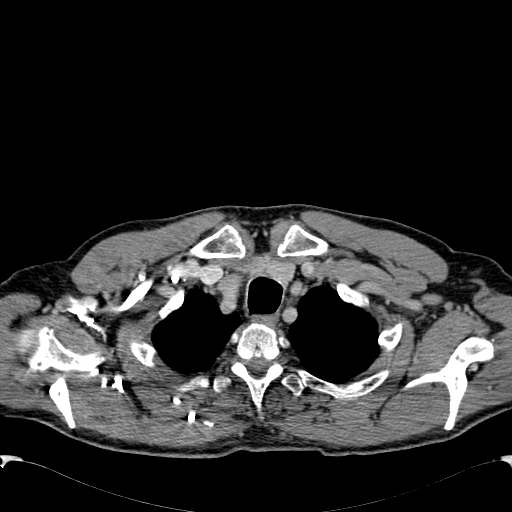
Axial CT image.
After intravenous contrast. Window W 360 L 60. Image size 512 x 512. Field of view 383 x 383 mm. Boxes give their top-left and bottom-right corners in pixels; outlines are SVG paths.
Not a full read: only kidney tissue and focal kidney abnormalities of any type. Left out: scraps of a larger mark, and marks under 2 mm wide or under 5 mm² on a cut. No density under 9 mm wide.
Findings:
The slice lies above the level of the kidneys, by about 24 cm; no kidney tissue is cut.